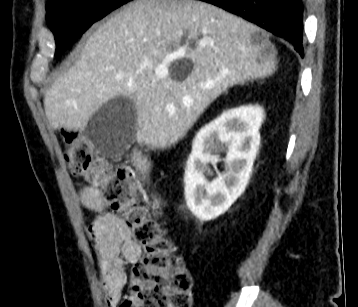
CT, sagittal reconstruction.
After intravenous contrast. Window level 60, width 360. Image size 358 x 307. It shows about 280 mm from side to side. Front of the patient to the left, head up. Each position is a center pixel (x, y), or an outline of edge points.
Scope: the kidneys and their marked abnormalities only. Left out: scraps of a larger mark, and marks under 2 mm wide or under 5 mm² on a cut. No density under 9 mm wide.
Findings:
Right kidney tissue: outline (245, 105) (258, 105) (264, 111) (264, 118) (260, 127) (260, 147) (255, 158) (253, 171) (250, 176) (250, 181) (242, 195) (232, 204) (226, 212) (216, 218) (202, 222) (191, 213) (187, 207) (185, 199) (184, 179) (186, 163) (192, 150) (192, 143) (197, 132) (203, 126) (215, 119) (224, 111).